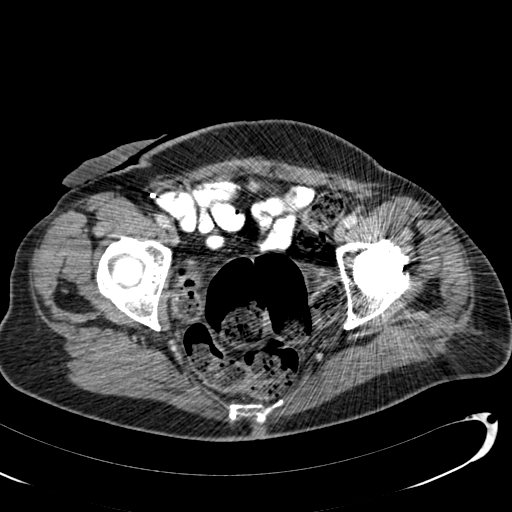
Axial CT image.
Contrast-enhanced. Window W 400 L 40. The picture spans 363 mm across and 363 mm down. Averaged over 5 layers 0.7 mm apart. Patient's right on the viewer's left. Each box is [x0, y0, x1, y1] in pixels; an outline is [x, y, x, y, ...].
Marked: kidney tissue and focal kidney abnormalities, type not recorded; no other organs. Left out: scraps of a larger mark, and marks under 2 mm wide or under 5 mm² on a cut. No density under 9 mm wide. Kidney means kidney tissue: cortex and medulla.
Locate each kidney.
No kidney is on this slice, which lies roughly 11 cm below the level of the kidneys.
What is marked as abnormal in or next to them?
None.